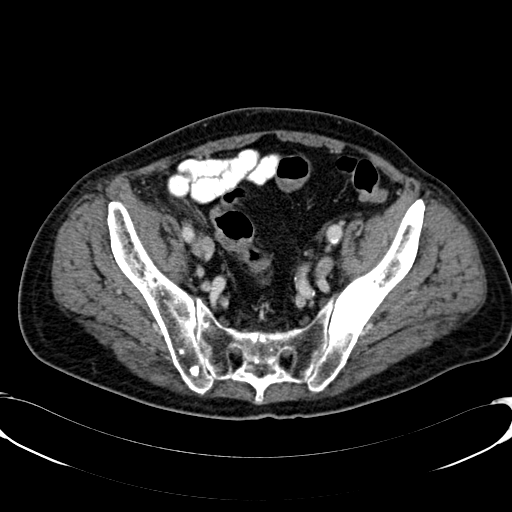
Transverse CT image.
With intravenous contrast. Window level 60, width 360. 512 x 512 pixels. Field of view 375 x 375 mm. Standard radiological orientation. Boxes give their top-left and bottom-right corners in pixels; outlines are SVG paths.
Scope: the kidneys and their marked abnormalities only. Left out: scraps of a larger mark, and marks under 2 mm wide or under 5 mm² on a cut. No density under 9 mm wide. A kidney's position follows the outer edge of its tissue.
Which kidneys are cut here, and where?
This slice is roughly 11 cm below the level of the kidneys and shows no kidney.
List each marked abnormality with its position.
None.